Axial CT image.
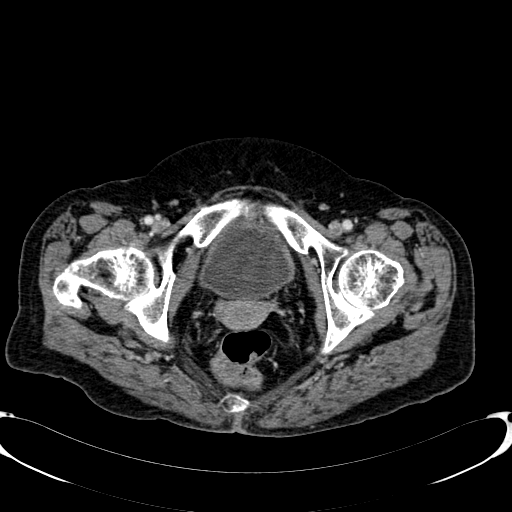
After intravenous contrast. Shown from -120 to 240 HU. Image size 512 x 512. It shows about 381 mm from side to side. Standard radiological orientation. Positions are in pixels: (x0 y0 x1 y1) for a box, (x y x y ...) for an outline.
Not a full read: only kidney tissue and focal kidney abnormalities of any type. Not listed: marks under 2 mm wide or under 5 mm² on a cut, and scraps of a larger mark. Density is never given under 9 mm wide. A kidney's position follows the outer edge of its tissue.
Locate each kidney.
This slice is roughly 14 cm below the level of the kidney and shows no kidney.
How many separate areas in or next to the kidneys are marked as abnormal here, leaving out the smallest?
None.